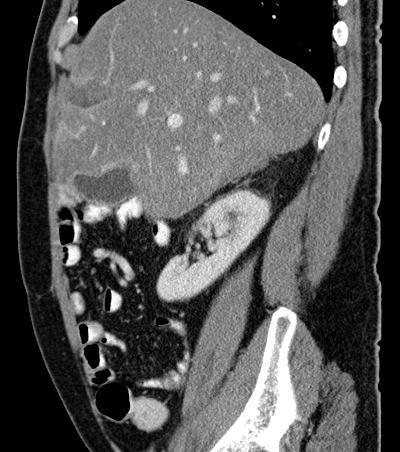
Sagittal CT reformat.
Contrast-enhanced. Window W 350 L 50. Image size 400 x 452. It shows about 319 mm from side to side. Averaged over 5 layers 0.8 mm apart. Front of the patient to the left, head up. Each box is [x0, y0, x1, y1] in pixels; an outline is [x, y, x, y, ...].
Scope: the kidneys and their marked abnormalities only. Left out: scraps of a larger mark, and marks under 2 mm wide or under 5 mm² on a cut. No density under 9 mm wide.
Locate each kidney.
Right kidney [155, 189, 271, 304].
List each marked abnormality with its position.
No focal abnormality is marked in the right kidney on this image.